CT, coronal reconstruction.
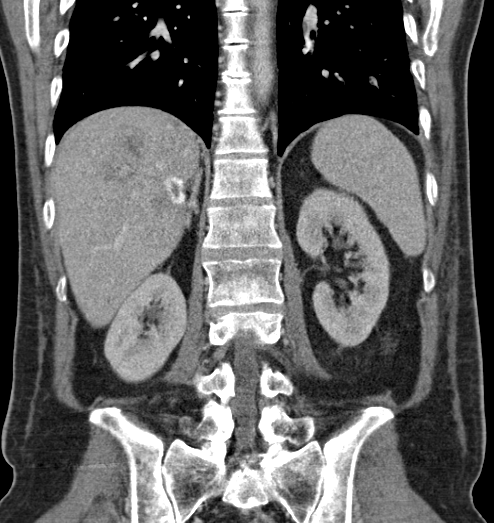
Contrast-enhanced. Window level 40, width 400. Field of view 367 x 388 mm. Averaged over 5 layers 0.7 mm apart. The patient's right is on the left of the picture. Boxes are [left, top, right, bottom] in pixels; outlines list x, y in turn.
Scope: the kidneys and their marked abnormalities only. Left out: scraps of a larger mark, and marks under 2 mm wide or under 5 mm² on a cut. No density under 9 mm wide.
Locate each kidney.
Right kidney tissue: [102, 271, 189, 383]. Left kidney tissue: [294, 187, 392, 349].
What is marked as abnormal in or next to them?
No focal abnormality is marked in the right kidney on this image.